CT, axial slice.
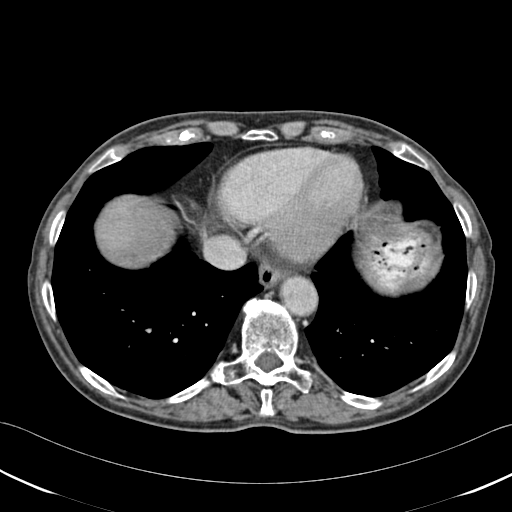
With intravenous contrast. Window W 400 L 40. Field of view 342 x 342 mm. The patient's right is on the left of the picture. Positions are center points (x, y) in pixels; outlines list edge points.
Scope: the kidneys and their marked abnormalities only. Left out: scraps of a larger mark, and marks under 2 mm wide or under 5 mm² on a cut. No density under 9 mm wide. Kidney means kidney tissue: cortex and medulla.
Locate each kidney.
This slice is roughly 7 cm above the level of the kidneys and shows no kidney.
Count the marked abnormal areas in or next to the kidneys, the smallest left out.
None.